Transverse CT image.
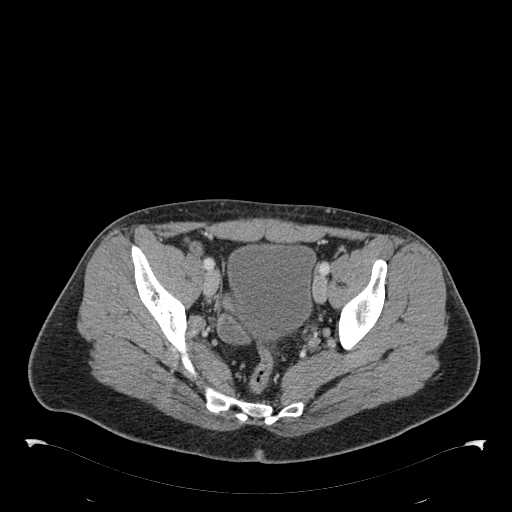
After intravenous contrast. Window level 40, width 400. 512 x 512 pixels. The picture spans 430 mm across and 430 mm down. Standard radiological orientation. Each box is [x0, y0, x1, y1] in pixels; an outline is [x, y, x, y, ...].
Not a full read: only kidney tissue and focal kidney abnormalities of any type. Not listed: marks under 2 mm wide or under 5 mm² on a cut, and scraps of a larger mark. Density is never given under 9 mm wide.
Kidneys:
This slice is about 15 cm below the level of the kidneys and shows no kidney.